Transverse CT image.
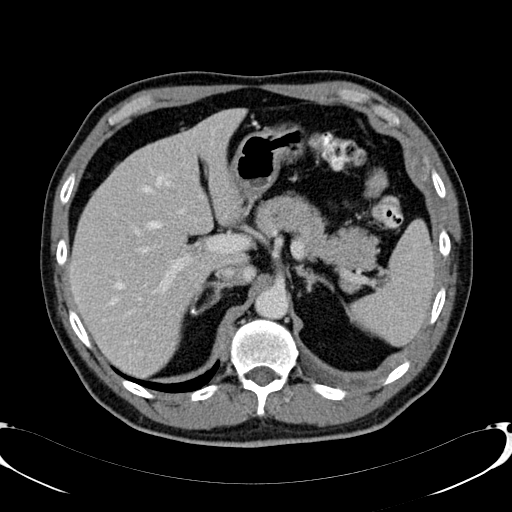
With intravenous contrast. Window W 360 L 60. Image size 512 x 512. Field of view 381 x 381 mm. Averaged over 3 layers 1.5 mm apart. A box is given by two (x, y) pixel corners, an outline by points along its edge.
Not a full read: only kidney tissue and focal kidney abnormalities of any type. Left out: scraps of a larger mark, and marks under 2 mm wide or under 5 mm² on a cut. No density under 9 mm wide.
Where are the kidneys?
The slice lies above the level of the kidneys, by less than 3 cm; no kidney tissue is cut.
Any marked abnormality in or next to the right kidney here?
No.
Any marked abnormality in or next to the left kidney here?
No.